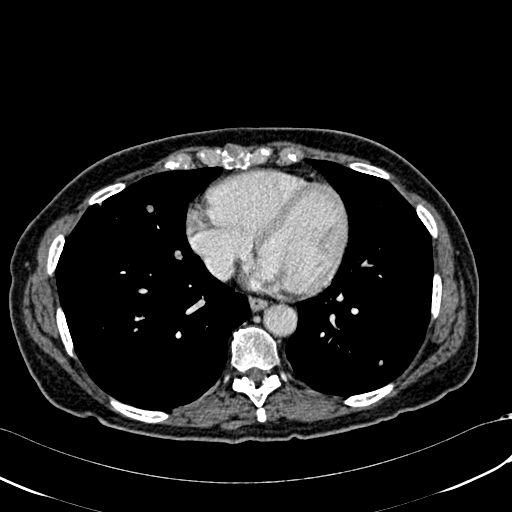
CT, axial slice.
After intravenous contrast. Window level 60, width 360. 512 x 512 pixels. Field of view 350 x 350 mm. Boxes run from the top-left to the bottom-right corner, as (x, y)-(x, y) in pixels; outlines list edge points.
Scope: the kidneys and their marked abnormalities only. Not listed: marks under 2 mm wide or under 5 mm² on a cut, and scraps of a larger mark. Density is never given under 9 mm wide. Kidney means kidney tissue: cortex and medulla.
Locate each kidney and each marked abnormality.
The slice lies above the level of the kidneys, by about 9 cm; no kidney tissue is cut.